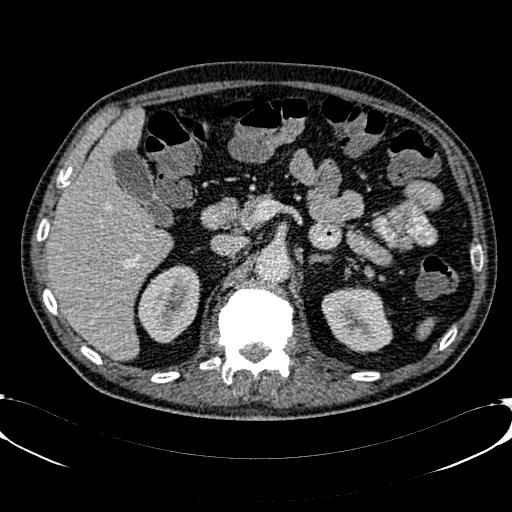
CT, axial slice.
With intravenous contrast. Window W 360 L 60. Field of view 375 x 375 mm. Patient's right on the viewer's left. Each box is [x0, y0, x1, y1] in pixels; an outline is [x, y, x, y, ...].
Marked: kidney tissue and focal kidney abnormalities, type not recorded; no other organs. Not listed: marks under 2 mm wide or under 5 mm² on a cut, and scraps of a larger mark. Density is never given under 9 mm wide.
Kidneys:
The right renal parenchyma is at [137, 264, 201, 344], cut through its upper pole. The left renal parenchyma is at [321, 287, 392, 354]; the slice crosses its upper pole.
No abnormality is recorded in either kidney on this cut.